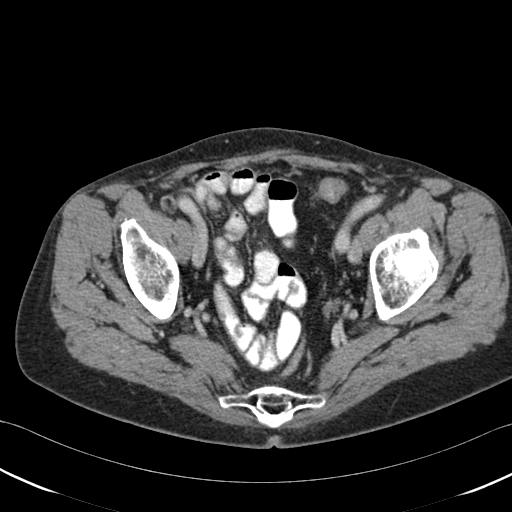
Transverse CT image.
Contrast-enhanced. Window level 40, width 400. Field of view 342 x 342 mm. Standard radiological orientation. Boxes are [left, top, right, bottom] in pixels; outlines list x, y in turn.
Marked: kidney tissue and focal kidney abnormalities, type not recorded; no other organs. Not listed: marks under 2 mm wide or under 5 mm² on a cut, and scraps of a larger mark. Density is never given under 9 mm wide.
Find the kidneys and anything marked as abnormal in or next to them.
The slice lies below the level of the kidneys, by about 10 cm; no kidney tissue is cut.